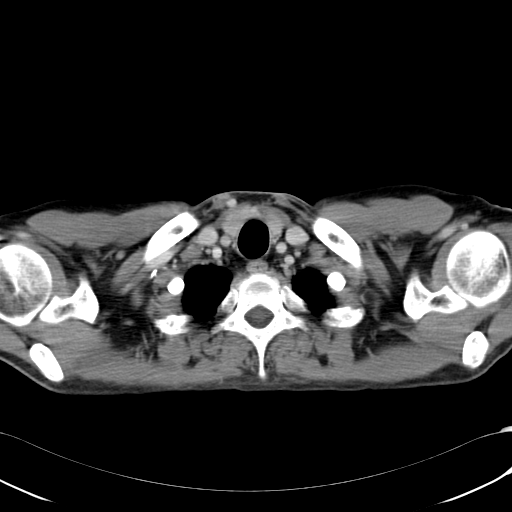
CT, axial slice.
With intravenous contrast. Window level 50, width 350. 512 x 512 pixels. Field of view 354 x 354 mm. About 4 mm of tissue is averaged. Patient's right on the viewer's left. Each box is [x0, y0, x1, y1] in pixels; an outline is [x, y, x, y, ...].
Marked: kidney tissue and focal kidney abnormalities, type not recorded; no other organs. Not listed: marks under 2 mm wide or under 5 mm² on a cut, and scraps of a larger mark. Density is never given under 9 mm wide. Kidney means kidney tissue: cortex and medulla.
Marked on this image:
This slice is about 30 cm above the level of the kidneys and shows no kidney.